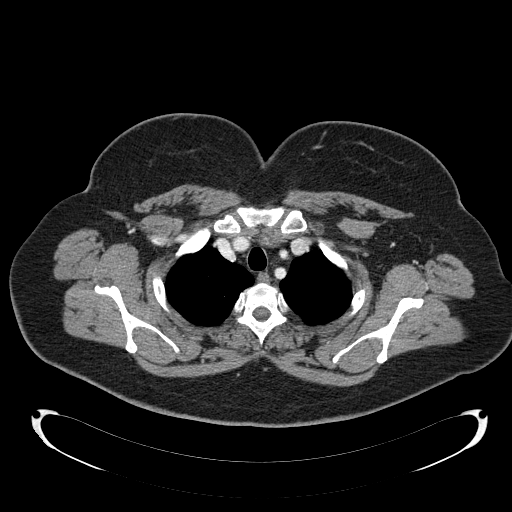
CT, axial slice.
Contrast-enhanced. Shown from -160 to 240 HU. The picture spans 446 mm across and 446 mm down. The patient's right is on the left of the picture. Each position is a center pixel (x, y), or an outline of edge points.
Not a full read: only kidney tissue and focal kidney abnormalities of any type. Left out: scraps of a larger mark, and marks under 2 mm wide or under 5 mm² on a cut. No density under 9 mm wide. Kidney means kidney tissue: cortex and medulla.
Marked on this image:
The slice lies above the level of the kidneys, by about 24 cm; no kidney tissue is cut.